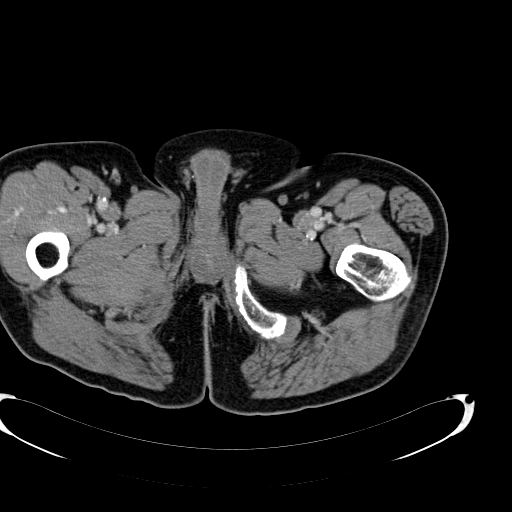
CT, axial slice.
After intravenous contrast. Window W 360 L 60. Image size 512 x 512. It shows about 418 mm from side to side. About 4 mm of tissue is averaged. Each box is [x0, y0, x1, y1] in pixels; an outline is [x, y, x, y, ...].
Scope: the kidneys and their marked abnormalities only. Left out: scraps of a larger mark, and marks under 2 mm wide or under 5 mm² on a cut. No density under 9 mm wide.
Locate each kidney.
The slice lies below the level of the kidneys, by about 21 cm; no kidney tissue is cut.
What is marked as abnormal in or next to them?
None.